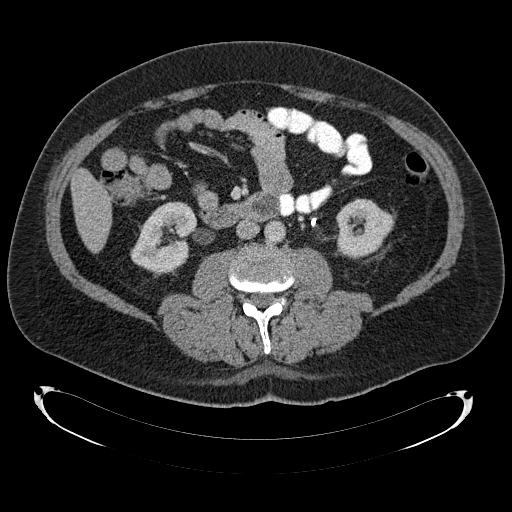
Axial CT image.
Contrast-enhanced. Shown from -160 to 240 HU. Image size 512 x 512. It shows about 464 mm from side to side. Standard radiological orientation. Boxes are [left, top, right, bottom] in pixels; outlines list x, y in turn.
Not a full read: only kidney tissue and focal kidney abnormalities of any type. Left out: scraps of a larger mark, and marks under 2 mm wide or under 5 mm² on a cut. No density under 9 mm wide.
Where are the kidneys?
Right kidney [129, 200, 199, 275]. Left kidney tissue: [335, 197, 395, 259].
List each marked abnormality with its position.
No focal lesion is recorded in either kidney on this cut.